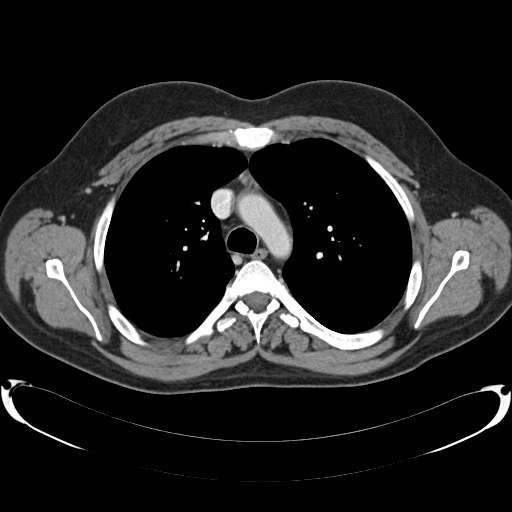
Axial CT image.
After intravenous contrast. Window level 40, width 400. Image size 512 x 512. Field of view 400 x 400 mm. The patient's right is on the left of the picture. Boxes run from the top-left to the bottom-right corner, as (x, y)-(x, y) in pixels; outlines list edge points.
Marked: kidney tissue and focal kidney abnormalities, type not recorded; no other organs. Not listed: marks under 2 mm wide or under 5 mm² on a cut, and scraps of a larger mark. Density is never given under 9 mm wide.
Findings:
This slice is roughly 20 cm above the level of the kidneys and shows no kidney.